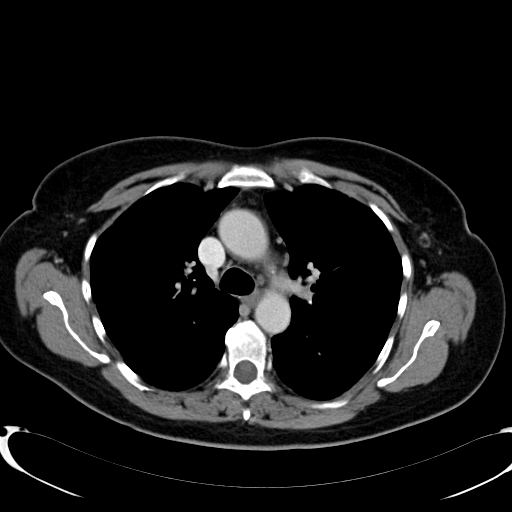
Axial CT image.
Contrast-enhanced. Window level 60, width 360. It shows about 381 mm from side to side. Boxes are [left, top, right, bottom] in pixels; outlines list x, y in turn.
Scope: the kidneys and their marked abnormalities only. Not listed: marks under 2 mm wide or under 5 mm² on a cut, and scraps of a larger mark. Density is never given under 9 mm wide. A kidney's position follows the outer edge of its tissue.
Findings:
No kidney is on this slice, which lies about 17 cm above the level of the kidneys.